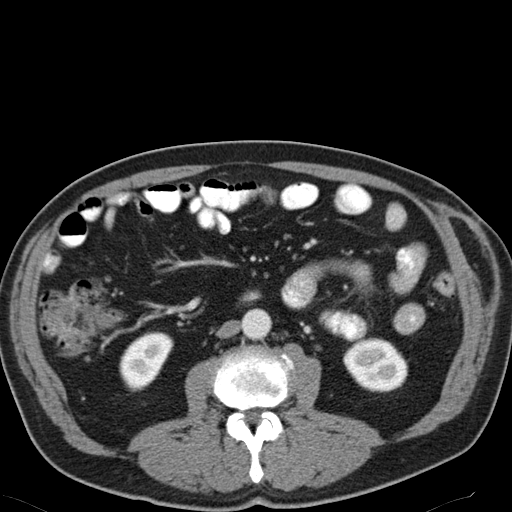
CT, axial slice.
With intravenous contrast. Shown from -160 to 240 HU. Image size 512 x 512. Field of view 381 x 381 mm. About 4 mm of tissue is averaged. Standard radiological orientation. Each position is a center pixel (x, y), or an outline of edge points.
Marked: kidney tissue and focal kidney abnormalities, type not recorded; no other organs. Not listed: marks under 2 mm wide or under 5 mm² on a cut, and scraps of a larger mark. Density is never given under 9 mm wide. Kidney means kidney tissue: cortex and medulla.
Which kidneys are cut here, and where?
Right kidney tissue: outline (148, 333) (164, 333) (165, 335) (171, 337) (173, 347) (156, 378) (148, 386) (141, 388) (140, 390) (133, 390) (126, 384) (124, 377) (122, 376) (122, 357) (124, 356) (126, 349) (134, 341) (142, 336) (147, 335), at the level of its lower pole. Left kidney tissue: outline (370, 339) (380, 339) (387, 341) (406, 360) (407, 376) (402, 386) (391, 391) (368, 390) (367, 388) (360, 386) (353, 378) (351, 373) (348, 371) (344, 363) (345, 353) (353, 345) (359, 343) (360, 341), cut through its lower pole.
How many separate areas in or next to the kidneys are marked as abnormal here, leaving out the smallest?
None.
No focal abnormality is marked in either kidney on this image.